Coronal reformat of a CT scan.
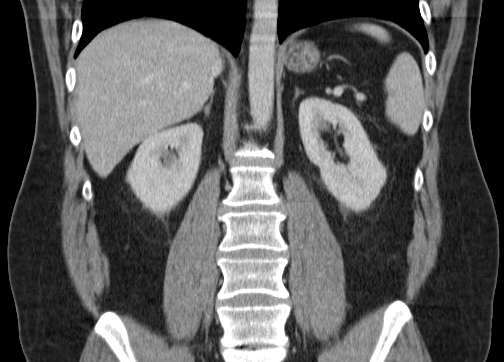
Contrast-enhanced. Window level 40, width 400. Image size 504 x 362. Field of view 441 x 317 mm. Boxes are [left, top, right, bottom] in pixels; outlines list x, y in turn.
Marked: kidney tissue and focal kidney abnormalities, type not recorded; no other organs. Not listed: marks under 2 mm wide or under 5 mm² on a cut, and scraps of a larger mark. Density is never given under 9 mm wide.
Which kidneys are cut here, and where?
Right kidney tissue: [125, 120, 205, 215]. Left kidney tissue: [297, 95, 388, 211].
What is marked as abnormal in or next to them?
No focal abnormality is marked in either kidney on this image.